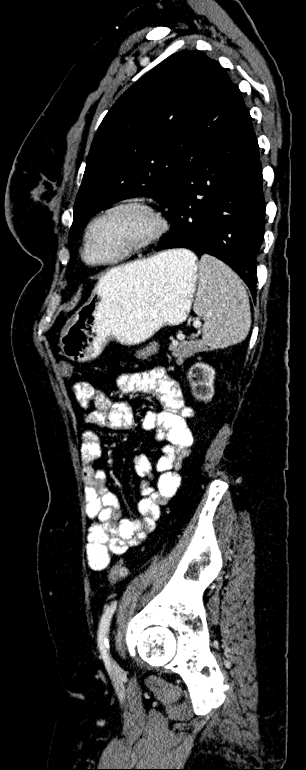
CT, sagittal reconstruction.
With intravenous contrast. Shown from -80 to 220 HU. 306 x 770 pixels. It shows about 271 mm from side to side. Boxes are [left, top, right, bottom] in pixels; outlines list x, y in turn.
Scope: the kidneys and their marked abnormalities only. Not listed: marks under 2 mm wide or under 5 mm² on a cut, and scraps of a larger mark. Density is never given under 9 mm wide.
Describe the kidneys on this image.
The left renal parenchyma is at [185, 361, 218, 403].
The left kidney shows no marked abnormality here.